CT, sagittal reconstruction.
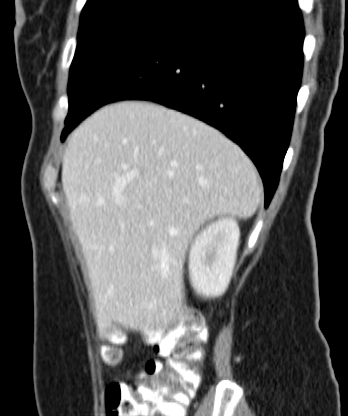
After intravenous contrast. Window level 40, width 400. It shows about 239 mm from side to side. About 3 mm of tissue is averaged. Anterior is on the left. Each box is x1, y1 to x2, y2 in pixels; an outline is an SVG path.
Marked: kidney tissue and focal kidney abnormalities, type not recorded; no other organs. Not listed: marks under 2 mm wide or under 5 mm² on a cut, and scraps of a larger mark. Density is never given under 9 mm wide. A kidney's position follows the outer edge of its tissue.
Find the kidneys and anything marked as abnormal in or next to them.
Right kidney tissue: x1=187 y1=215 x2=242 y2=299.
No focal lesion is recorded in the right kidney on this cut.